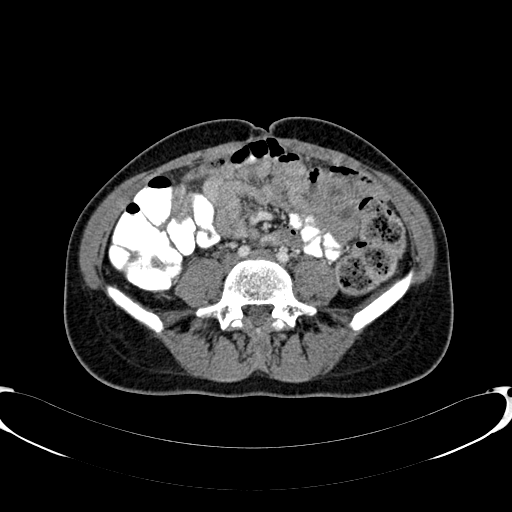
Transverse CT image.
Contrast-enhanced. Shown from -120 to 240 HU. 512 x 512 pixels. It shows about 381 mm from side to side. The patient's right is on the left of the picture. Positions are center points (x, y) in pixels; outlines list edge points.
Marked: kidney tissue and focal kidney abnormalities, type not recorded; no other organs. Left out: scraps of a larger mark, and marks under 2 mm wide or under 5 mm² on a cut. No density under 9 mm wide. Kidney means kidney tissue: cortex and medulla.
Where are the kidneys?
This slice is less than 3 cm below the level of the kidneys and shows no kidney.
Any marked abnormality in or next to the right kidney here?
No.
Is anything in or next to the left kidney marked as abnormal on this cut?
No.